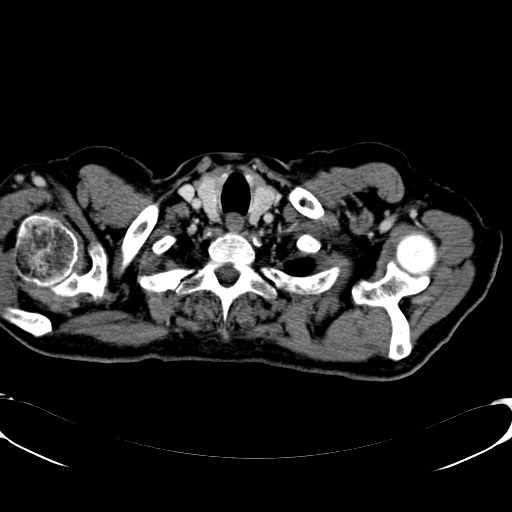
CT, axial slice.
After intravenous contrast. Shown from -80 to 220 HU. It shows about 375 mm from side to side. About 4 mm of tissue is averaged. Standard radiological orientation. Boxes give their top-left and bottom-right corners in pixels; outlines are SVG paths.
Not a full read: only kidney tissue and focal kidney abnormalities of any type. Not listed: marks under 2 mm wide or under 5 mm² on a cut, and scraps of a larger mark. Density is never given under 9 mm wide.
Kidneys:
This slice is roughly 27 cm above the level of the kidneys and shows no kidney.